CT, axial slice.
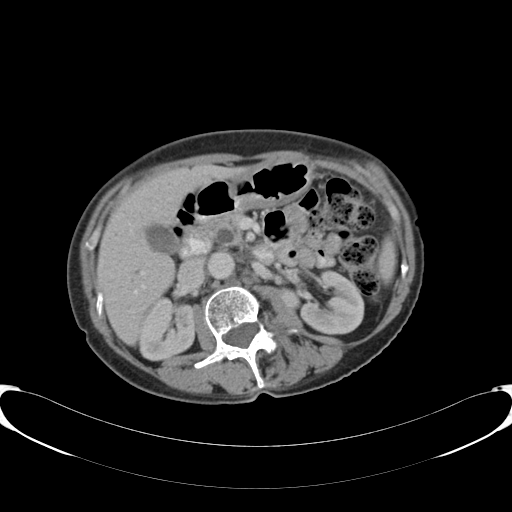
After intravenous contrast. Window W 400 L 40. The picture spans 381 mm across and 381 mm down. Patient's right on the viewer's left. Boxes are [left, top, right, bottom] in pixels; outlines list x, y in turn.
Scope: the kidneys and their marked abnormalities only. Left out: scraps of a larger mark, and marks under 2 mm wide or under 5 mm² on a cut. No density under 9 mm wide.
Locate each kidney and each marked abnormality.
The right renal parenchyma is at [137, 296, 197, 363]. Left kidney tissue: in two parts, outline [282, 291, 293, 291, 298, 295, 298, 299, 300, 301, 294, 310, 292, 309, 289, 310, 286, 308, 281, 299, 281, 292] and outline [329, 271, 336, 272, 354, 284, 364, 301, 364, 317, 362, 322, 355, 330, 345, 334, 322, 333, 307, 324, 301, 316, 301, 306, 305, 303, 317, 304, 326, 310, 329, 308, 328, 300, 334, 297, 334, 291, 332, 288, 319, 283, 320, 275, 323, 272]; the slice crosses its middle third.
No focal abnormality is recorded in either kidney on this cut.